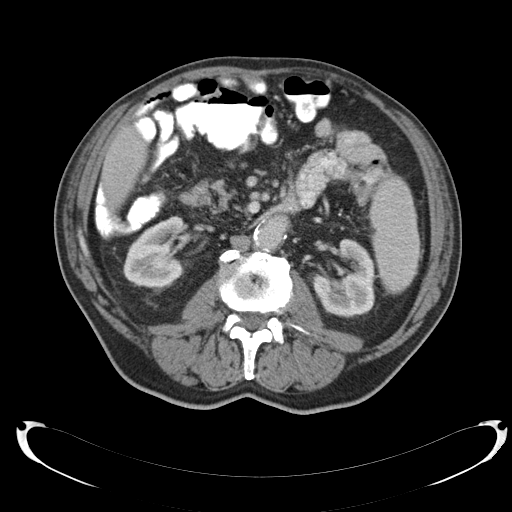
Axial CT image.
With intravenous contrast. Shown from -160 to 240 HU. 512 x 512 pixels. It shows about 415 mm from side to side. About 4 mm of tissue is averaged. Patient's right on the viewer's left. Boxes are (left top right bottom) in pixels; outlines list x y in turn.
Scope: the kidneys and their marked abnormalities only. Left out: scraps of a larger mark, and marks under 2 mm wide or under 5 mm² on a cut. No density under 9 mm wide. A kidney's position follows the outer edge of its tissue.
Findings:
The right renal parenchyma is at (122 215 186 290), at the level of its interpolar region. The left renal parenchyma is at (310 237 376 319), at the level of its interpolar region.
No focal abnormality is marked in the right kidney on this image.